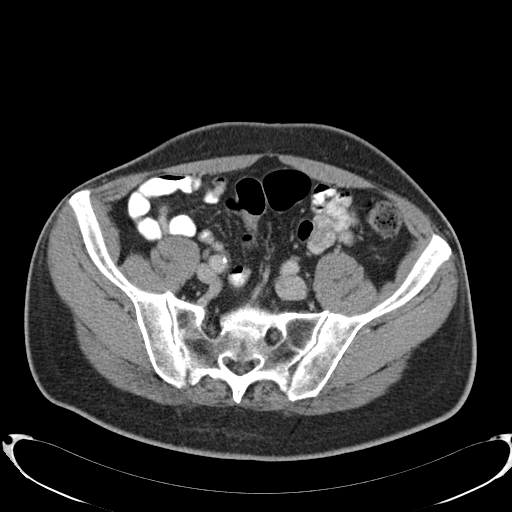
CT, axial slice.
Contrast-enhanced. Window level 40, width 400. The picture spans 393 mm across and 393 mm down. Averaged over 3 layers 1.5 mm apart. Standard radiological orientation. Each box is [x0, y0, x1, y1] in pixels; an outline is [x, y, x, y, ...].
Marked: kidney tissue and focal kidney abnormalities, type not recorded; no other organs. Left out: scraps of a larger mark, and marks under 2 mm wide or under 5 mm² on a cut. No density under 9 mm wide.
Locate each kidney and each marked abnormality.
The slice lies below the level of the kidneys, by roughly 8 cm; no kidney tissue is cut.